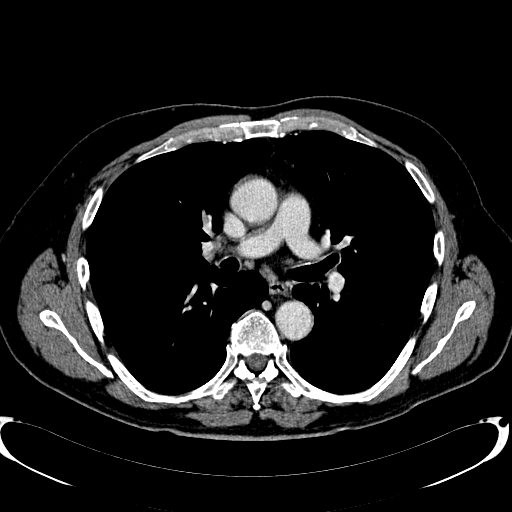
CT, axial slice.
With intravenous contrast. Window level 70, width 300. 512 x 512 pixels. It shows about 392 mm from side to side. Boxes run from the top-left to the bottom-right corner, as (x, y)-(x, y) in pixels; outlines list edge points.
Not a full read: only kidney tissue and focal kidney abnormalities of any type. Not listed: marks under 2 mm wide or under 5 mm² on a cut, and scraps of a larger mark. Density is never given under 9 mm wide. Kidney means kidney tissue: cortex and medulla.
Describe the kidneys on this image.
No kidney is on this slice, which lies about 15 cm above the level of the kidneys.